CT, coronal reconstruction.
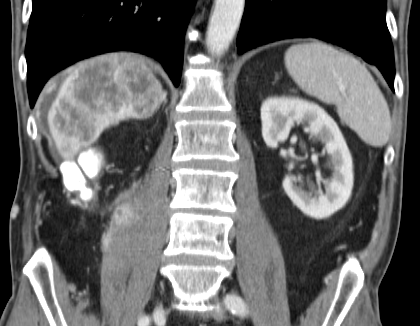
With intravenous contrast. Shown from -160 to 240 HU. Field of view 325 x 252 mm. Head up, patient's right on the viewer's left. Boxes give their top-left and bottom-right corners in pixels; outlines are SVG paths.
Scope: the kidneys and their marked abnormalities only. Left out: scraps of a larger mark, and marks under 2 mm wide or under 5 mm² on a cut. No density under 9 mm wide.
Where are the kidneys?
The right kidney is absent. The left renal parenchyma is at x1=259 y1=94 x2=355 y2=222.
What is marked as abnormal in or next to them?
No focal abnormality is marked in the left kidney on this image.